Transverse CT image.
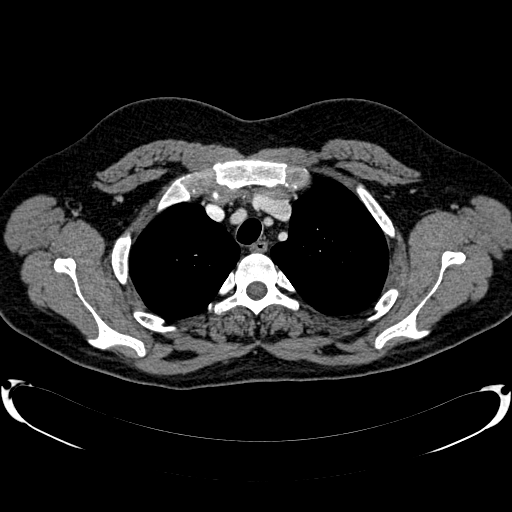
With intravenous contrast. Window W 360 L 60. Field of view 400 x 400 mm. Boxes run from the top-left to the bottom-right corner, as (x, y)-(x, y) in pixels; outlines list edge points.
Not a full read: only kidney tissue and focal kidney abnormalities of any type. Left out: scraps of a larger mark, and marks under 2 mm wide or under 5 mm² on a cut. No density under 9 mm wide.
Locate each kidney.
This slice is roughly 24 cm above the level of the kidneys and shows no kidney.
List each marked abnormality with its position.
None.